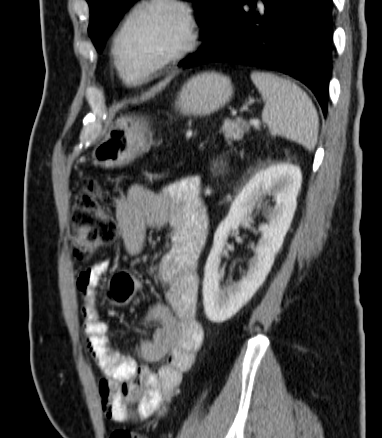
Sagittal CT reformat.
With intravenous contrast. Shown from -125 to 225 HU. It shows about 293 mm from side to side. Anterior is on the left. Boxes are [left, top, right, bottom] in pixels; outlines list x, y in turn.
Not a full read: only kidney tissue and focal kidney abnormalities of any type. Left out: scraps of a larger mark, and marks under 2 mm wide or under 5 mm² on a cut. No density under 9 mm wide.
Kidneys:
Left kidney [201, 160, 304, 326].
No focal abnormality is recorded in the left kidney on this cut.